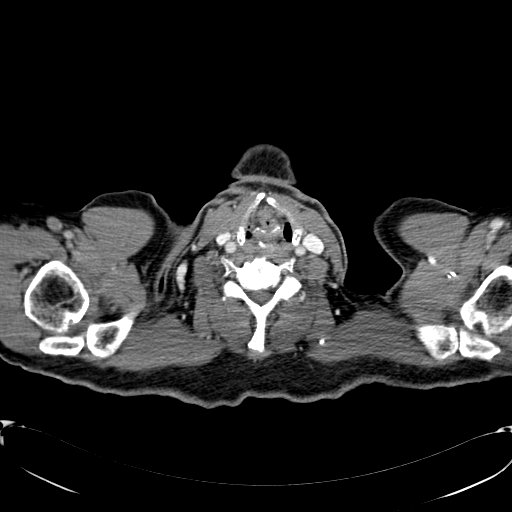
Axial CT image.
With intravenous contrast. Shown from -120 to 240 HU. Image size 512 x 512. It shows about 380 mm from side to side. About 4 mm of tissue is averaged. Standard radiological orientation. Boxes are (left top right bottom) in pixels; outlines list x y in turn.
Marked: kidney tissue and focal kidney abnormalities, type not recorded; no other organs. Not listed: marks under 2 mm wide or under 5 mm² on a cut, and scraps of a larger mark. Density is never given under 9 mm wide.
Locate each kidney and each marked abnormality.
The slice lies above the level of the kidney, by roughly 30 cm; no kidney tissue is cut.